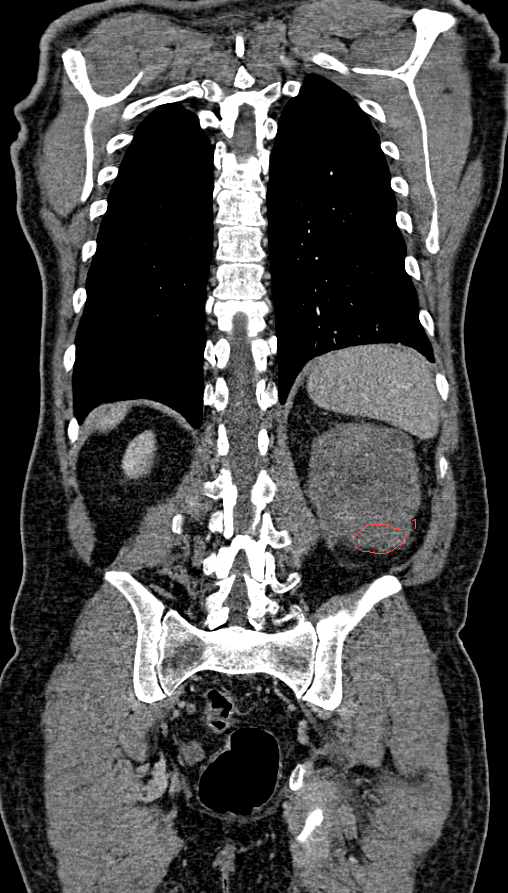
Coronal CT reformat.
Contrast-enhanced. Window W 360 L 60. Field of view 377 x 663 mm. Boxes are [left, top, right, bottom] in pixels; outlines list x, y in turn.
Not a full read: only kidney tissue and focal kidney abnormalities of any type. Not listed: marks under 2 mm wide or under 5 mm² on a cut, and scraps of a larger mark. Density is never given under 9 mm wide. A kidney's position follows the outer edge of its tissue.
The right renal parenchyma is at [123, 429, 157, 478]. Left kidney tissue: outline [356, 423, 379, 424, 396, 432, 407, 435, 408, 445, 416, 459, 420, 476, 418, 506, 408, 525, 407, 530, 392, 530, 385, 526, 369, 527, 362, 531, 356, 539, 355, 542, 358, 545, 358, 548, 342, 544, 333, 537, 313, 504, 306, 490, 305, 481, 315, 444, 326, 434].
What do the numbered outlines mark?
1. 38 by 21 mm lesion of the left kidney, lateral part, mean about 30 HU, similar to the adjacent parenchyma (30 HU).